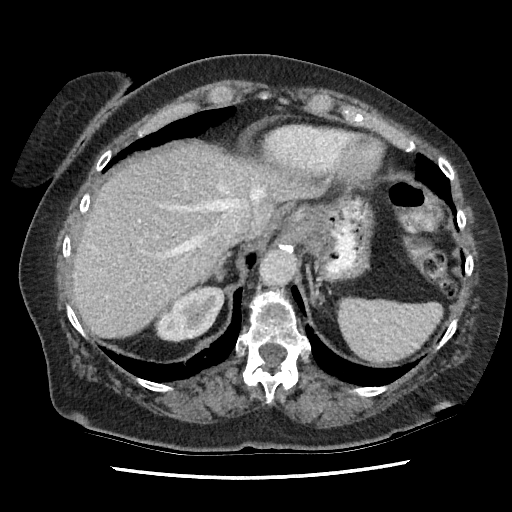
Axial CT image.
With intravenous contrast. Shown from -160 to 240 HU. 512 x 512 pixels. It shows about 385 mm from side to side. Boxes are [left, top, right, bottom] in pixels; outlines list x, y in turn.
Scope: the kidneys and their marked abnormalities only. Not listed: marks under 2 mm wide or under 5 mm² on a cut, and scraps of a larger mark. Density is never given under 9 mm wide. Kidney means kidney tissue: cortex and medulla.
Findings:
Right kidney [155, 285, 226, 343]; the slice crosses its upper pole. No left kidney on this image.
No focal abnormality is marked in the right kidney on this image.